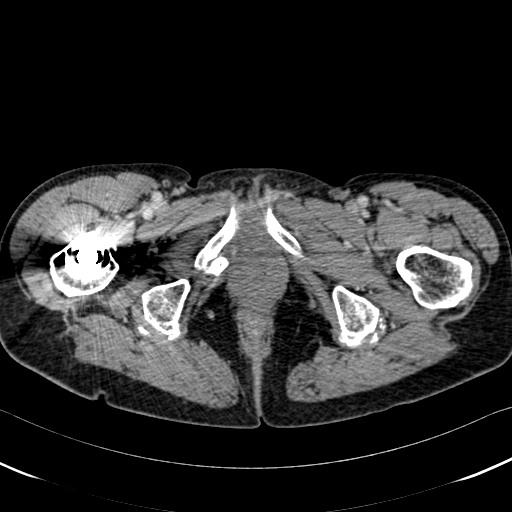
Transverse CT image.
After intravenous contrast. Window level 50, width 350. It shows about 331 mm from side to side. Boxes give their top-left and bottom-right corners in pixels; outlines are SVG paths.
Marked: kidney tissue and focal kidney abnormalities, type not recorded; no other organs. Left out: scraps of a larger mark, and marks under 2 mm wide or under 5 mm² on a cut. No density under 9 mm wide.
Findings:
The slice lies below the level of the kidneys, by about 15 cm; no kidney tissue is cut.